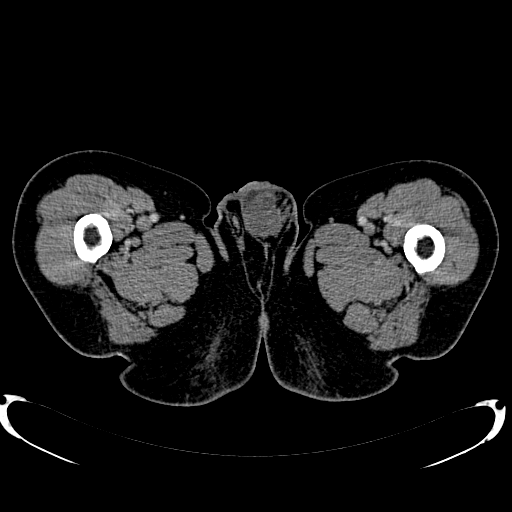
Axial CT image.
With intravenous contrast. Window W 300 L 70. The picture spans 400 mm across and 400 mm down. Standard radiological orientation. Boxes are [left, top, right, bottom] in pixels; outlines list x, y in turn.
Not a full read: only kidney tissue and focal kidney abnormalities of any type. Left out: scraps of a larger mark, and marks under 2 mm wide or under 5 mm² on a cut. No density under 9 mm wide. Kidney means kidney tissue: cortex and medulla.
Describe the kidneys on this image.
The slice lies below the level of the kidneys, by roughly 27 cm; no kidney tissue is cut.